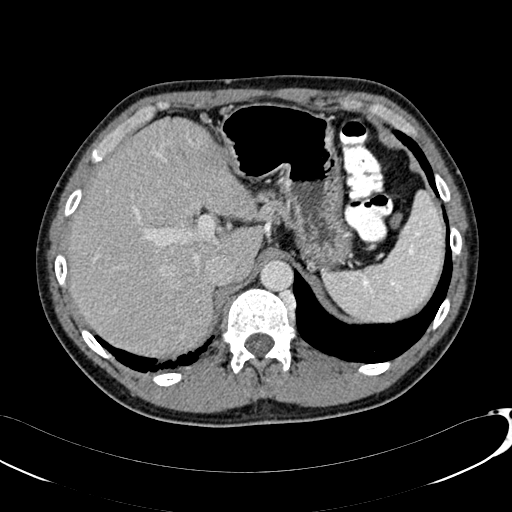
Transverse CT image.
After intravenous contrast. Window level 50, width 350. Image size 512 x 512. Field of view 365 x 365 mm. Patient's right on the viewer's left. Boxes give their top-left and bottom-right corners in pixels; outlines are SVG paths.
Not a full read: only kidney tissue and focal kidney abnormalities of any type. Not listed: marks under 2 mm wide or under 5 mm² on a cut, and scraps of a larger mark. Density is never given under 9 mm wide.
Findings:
No kidney is on this slice, which lies less than 3 cm above the level of the kidneys.